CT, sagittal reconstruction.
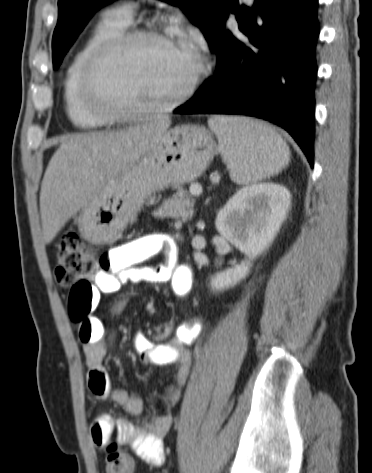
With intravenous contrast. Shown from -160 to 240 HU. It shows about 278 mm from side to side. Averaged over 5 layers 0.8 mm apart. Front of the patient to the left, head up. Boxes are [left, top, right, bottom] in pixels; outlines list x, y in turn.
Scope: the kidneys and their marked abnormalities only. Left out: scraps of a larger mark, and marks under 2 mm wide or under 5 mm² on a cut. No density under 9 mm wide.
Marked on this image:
Left kidney tissue: outline [261, 182, 275, 182, 286, 187, 290, 193, 291, 200, 288, 209, 288, 214, 268, 248, 254, 261, 251, 262, 246, 276, 230, 287, 214, 289, 212, 287, 211, 281, 216, 273, 219, 273, 224, 269, 236, 267, 246, 259, 246, 257, 230, 241, 225, 240, 217, 230, 215, 226, 217, 215, 220, 209, 224, 207, 226, 202, 239, 189, 250, 184].
No focal abnormality is marked in the left kidney on this image.